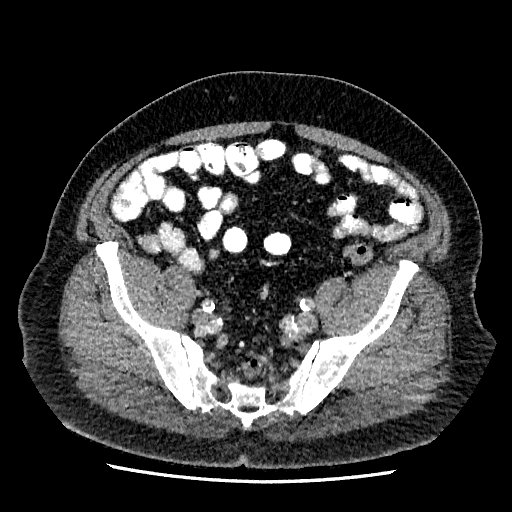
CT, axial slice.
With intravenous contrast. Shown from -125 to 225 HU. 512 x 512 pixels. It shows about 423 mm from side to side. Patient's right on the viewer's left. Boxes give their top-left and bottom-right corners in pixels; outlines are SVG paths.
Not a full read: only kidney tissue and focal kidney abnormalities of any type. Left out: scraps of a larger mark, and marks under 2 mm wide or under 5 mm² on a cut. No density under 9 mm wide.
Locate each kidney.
The slice lies below the level of the kidneys, by roughly 6 cm; no kidney tissue is cut.
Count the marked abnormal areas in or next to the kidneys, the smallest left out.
None.